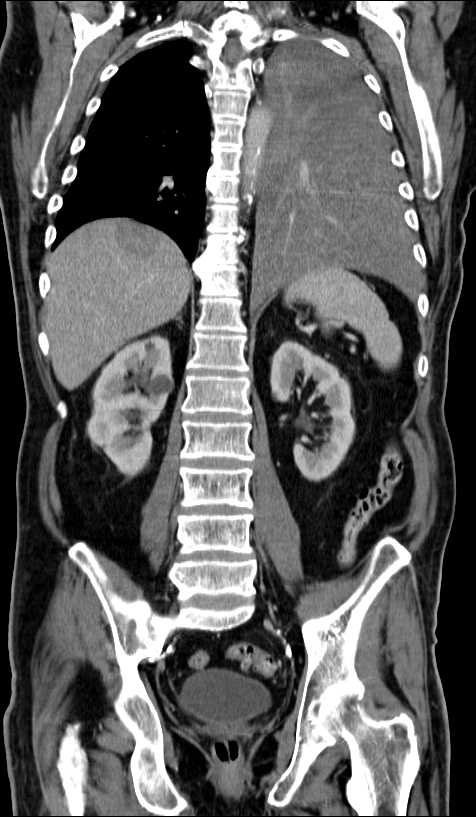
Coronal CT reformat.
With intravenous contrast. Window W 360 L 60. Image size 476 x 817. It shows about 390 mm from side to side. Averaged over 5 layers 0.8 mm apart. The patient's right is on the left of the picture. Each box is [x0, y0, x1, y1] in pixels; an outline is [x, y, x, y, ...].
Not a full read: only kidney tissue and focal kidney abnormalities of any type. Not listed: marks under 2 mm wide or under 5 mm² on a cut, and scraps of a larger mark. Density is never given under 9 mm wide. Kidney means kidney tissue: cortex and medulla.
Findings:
Right kidney tissue: outline [154, 334, 162, 335, 162, 337, 169, 342, 171, 355, 171, 373, 173, 375, 173, 379, 167, 375, 157, 375, 153, 377, 145, 366, 142, 366, 133, 373, 129, 373, 125, 379, 127, 389, 126, 390, 128, 393, 137, 392, 142, 397, 147, 396, 149, 392, 156, 397, 169, 393, 167, 402, 162, 412, 157, 420, 150, 426, 149, 428, 152, 435, 152, 449, 147, 462, 141, 471, 136, 475, 127, 476, 121, 472, 117, 466, 110, 460, 103, 449, 93, 442, 88, 433, 88, 423, 91, 419, 94, 407, 93, 393, 96, 387, 97, 380, 101, 376, 103, 369, 114, 359, 120, 351, 133, 342, 136, 342, 140, 339, 148, 338]. The left renal parenchyma is at [269, 339, 357, 484].
[{"finding": "focal abnormality", "kidney": "right", "site": "upper pole", "size": "0.8 x 0.6 cm", "location": "[144, 341, 155, 352]"},
{"finding": "focal abnormality", "kidney": "right", "site": "medial part", "size": "2.2 x 1.8 cm", "density": "about 10 HU inside, close to water in density", "location": "[146, 374, 175, 398]"},
{"finding": "focal abnormality", "kidney": "left", "site": "medial part", "size": "0.7 x 0.5 cm", "location": "[270, 391, 279, 400]"}]